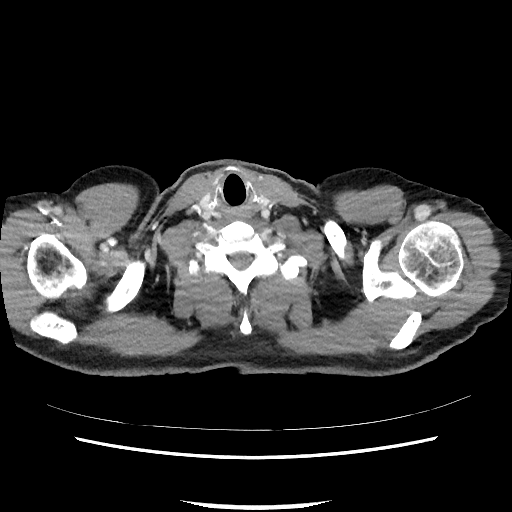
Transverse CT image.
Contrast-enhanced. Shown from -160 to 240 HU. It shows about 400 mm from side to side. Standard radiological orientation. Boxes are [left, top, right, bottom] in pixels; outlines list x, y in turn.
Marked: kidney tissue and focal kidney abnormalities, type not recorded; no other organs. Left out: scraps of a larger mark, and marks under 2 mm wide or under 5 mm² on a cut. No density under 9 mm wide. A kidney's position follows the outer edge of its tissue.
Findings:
No kidney is on this slice, which lies roughly 28 cm above the level of the kidneys.